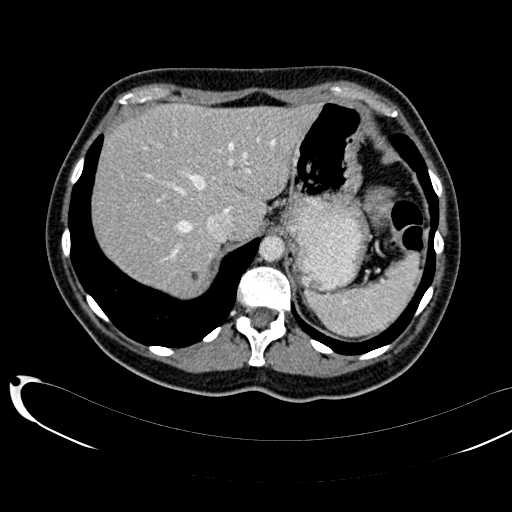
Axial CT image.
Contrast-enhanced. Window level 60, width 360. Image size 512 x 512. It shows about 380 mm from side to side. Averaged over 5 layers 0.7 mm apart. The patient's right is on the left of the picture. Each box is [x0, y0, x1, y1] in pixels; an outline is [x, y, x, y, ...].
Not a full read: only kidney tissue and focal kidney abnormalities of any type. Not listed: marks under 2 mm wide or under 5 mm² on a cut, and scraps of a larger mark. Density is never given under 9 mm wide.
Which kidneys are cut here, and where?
This slice is less than 3 cm above the level of the kidneys and shows no kidney.
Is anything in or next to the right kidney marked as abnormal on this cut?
No.
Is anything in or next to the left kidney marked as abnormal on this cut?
No.